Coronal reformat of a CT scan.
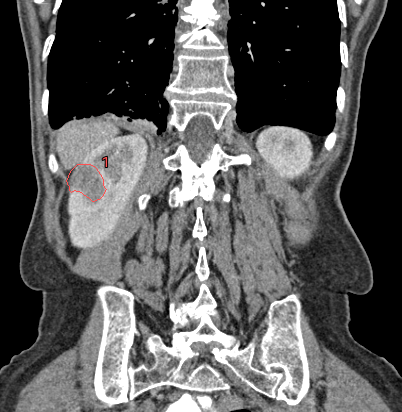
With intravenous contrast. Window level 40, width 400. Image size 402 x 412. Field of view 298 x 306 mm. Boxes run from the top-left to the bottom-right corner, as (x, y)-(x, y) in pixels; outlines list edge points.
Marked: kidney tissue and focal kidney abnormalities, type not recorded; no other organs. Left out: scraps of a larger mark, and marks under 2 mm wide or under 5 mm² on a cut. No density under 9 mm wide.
Right kidney tissue: outline (135, 133) (142, 134) (147, 143) (147, 158) (145, 160) (145, 168) (141, 175) (140, 181) (137, 185) (137, 189) (131, 203) (122, 216) (120, 224) (115, 232) (107, 236) (90, 250) (78, 248) (70, 239) (68, 186) (71, 186) (72, 191) (73, 189) (80, 190) (93, 200) (99, 198) (105, 190) (102, 186) (102, 180) (94, 168) (90, 166) (82, 166) (82, 159) (98, 146) (111, 139) (114, 139) (118, 136) (131, 136). The left renal parenchyma is at (255, 123)-(314, 183).
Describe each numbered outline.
1. 2.9 x 2.4 cm lesion of the right kidney, lateral middle third, average density 60 HU, hypodense to the adjacent parenchyma (120 HU).